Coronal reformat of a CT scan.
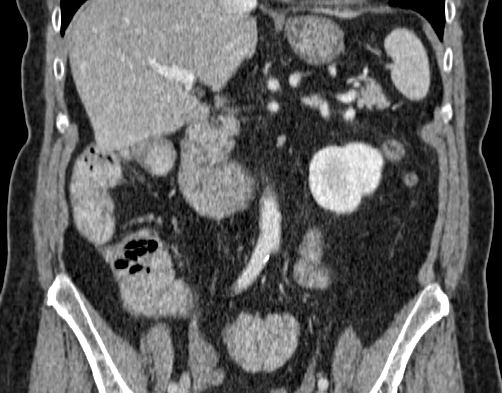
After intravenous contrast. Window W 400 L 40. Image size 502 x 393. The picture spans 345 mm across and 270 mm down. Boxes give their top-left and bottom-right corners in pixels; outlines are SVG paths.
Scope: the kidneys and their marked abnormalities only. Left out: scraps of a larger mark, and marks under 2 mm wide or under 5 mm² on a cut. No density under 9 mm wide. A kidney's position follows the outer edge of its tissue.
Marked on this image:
The right kidney is not seen on this cut. Left kidney tissue: outline M354 142L359 144H367L378 149L377 151L379 153H382L385 162L382 177L375 190L365 196L352 212L349 214H341L339 212H333L320 205L311 191L309 175L311 162L313 160L314 153L321 148H336L338 146H347Z.
The left kidney shows no marked focal lesion here.